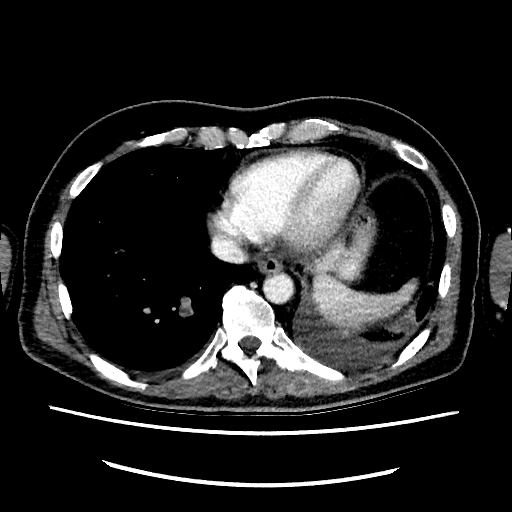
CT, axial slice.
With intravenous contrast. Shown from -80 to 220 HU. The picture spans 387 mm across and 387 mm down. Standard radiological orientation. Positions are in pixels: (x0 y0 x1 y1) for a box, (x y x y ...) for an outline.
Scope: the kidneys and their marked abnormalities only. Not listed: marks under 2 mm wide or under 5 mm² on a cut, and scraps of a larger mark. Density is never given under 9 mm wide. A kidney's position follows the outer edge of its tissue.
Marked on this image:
The slice lies above the level of the kidney, by about 7 cm; no kidney tissue is cut.